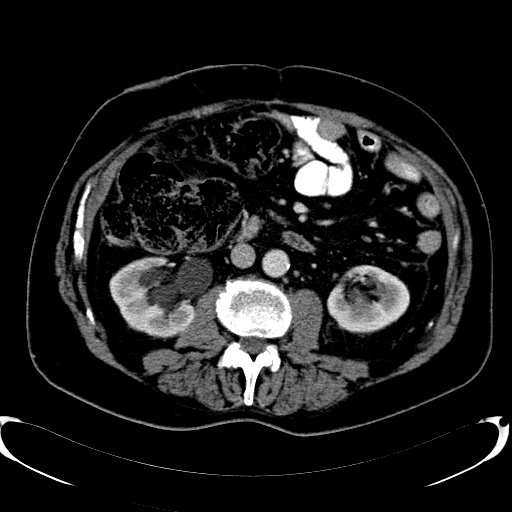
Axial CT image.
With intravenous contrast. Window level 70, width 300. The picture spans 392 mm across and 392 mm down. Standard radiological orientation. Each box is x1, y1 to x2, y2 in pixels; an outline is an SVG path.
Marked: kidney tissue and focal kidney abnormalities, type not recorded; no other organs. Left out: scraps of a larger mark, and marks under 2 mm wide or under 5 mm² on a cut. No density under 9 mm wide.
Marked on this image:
Right kidney x1=108 y1=255 x2=197 y2=339, cut through its mid portion. Left kidney tissue: x1=326 y1=263 x2=411 y2=335.
No focal abnormality is marked in either kidney on this image.